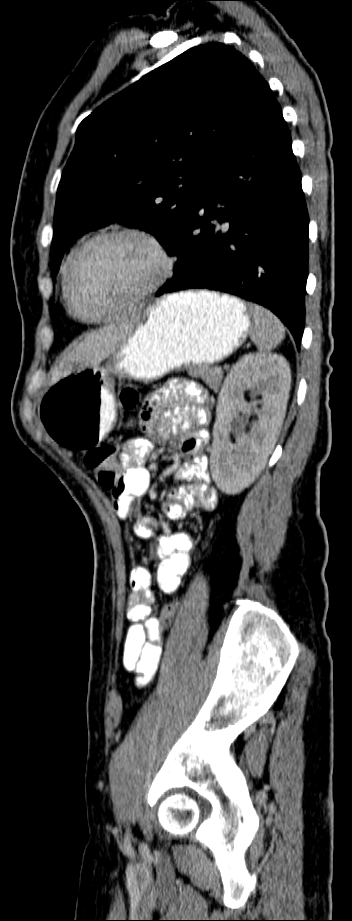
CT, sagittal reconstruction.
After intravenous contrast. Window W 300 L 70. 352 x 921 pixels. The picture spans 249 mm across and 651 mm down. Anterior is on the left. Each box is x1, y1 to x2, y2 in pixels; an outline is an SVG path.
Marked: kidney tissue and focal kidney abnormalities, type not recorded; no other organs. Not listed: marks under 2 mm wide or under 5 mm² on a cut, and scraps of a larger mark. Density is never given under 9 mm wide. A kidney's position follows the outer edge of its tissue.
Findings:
Left kidney tissue: outline M256 352H262L264 354H277L283 357L290 366L291 384L287 400L286 412L279 433L275 440L274 446L264 463L261 473L245 490L239 494H222L212 479L210 471V452L213 436L212 429L215 427L218 397L221 388L225 382L226 376L233 365L240 359L249 354H254Z.
No focal abnormality is marked in the left kidney on this image.